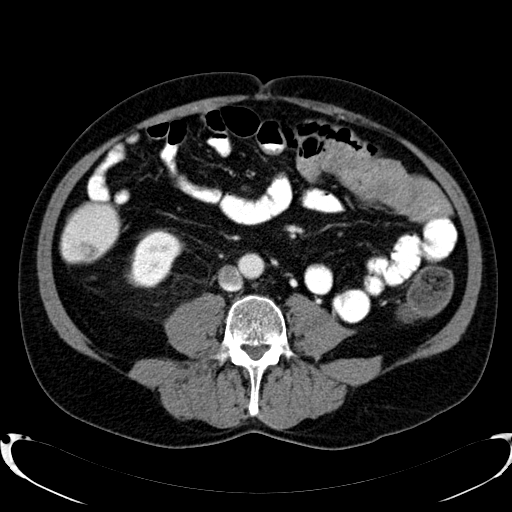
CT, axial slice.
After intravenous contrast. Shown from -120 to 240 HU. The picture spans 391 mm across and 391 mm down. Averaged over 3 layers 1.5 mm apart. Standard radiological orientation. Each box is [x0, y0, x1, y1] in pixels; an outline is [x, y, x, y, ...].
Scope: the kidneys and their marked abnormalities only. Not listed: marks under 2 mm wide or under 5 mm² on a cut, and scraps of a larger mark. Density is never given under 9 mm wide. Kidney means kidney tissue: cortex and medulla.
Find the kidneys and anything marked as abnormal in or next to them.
Right kidney tissue: outline [155, 232, 165, 232, 177, 237, 181, 241, 182, 250, 181, 253, 177, 256, 177, 258, 174, 260, 172, 267, 170, 268, 169, 274, 160, 283, 157, 284, 155, 287, 143, 287, 142, 285, 137, 285, 132, 282, 130, 278, 132, 258, 134, 257, 137, 245, 149, 234], at the level of its lower pole. The left kidney is not seen on this cut.